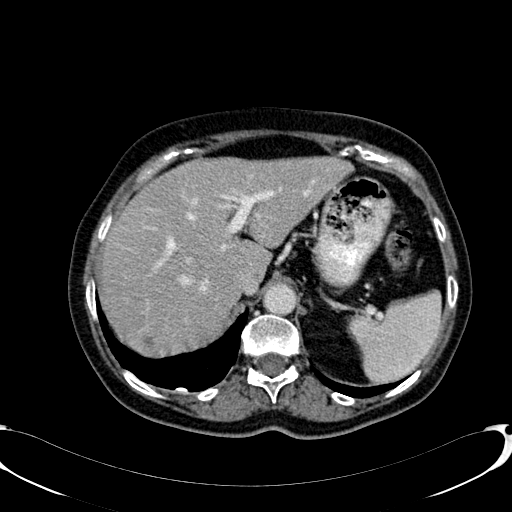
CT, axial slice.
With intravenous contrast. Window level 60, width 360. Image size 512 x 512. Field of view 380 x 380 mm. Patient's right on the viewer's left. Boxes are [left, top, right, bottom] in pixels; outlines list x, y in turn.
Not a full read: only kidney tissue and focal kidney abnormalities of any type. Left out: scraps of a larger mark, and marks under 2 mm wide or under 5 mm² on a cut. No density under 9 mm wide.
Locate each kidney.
This slice is less than 3 cm above the level of the kidneys and shows no kidney.
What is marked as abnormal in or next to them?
None.